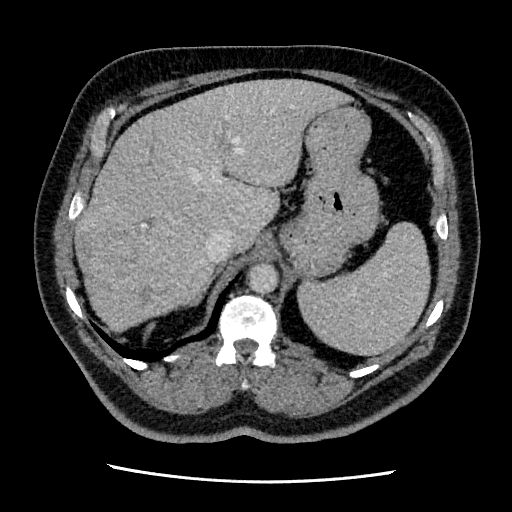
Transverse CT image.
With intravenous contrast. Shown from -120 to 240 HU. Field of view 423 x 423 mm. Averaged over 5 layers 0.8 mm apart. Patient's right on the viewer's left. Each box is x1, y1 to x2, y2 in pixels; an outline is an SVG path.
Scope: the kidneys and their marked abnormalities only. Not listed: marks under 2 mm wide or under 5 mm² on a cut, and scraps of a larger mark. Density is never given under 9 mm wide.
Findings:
The slice lies above the level of the kidneys, by less than 3 cm; no kidney tissue is cut.